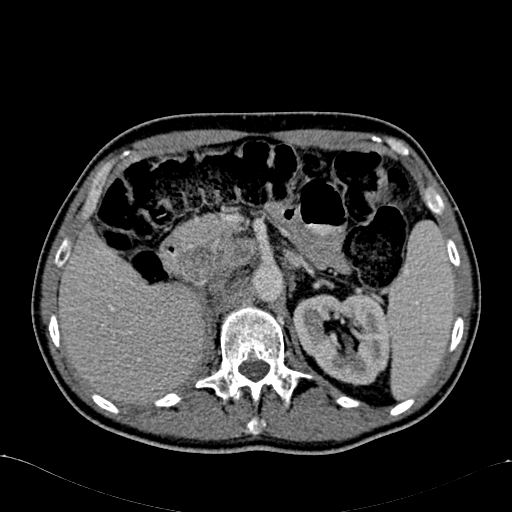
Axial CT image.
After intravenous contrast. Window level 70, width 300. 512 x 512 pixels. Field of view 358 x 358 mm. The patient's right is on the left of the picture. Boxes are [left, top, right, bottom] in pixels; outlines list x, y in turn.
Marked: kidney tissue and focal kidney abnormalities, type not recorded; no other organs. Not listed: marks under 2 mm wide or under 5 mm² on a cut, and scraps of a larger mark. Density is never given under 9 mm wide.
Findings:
The right kidney is absent. The left renal parenchyma is at [291, 293, 391, 387]; the slice crosses its upper pole.
No focal abnormality is recorded in the left kidney on this cut.